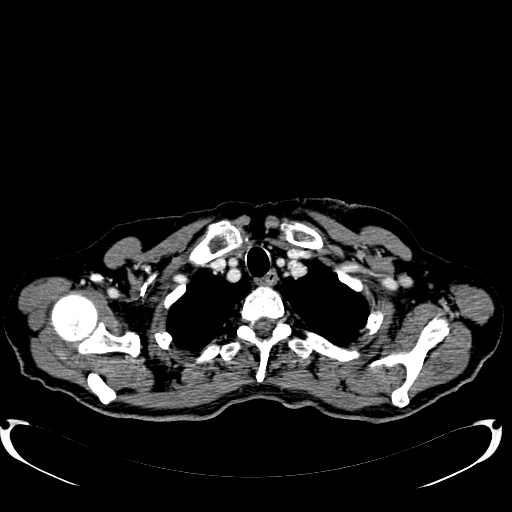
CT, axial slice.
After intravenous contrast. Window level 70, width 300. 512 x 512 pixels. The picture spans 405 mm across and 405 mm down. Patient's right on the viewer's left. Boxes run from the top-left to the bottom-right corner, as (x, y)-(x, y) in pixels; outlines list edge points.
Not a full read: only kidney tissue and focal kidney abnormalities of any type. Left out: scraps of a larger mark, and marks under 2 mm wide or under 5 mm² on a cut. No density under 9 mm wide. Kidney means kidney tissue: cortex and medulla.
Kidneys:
The slice lies above the level of the kidney, by about 27 cm; no kidney tissue is cut.